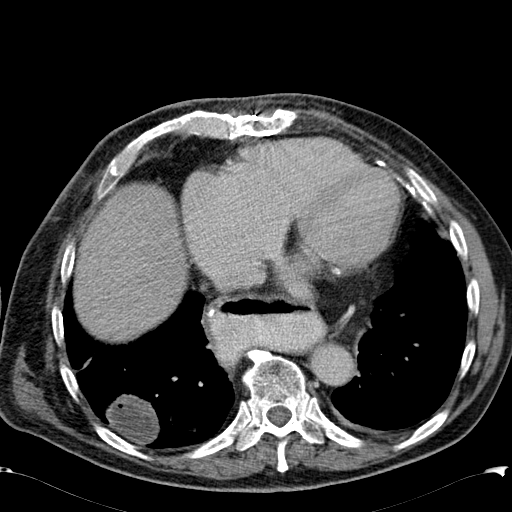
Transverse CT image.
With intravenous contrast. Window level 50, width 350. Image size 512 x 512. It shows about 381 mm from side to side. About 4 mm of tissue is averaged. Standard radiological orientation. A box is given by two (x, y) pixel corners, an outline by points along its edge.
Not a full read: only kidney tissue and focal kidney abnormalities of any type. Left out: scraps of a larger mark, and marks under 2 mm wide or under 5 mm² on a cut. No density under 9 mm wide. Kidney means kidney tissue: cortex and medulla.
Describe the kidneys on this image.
No kidney is on this slice, which lies roughly 6 cm above the level of the kidneys.